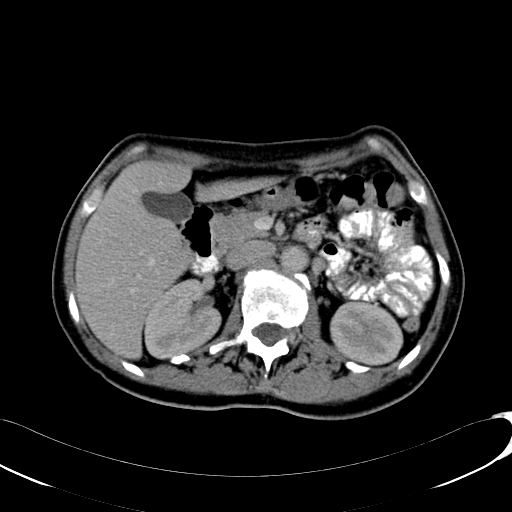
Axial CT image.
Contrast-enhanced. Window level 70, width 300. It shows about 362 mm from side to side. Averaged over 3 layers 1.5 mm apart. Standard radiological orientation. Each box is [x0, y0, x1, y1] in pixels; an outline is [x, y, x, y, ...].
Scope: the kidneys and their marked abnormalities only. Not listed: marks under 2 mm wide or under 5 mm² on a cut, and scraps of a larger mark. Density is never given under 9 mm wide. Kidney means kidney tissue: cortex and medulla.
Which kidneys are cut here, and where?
Right kidney [143, 278, 224, 361]; the slice crosses its interpolar region. Left kidney [328, 300, 405, 367].
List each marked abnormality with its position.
No focal lesion is recorded in either kidney on this cut.